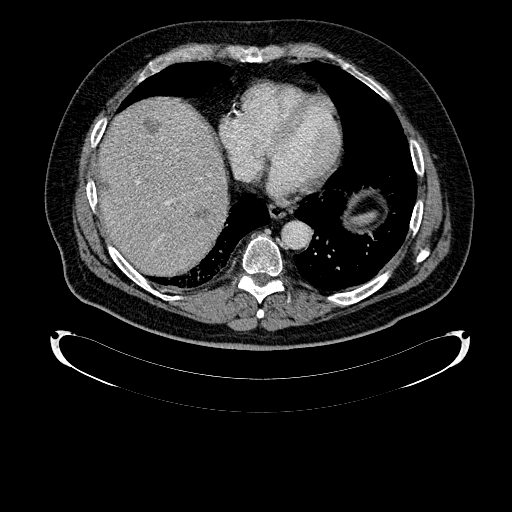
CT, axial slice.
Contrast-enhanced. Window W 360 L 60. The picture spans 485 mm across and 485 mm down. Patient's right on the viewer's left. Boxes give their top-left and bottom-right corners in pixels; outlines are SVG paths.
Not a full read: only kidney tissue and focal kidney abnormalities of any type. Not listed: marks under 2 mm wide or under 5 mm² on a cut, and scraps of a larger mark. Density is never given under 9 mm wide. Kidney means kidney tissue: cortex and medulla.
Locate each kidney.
This slice is roughly 8 cm above the level of the kidneys and shows no kidney.
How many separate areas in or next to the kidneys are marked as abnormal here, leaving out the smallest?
None.